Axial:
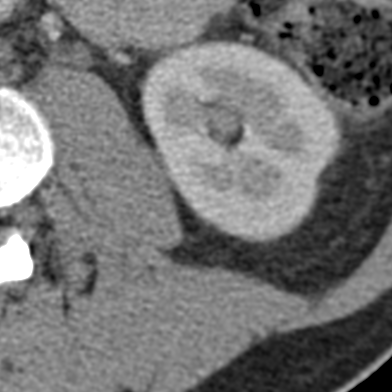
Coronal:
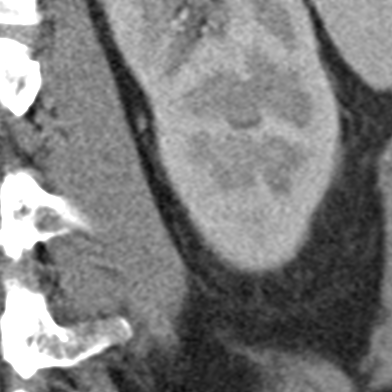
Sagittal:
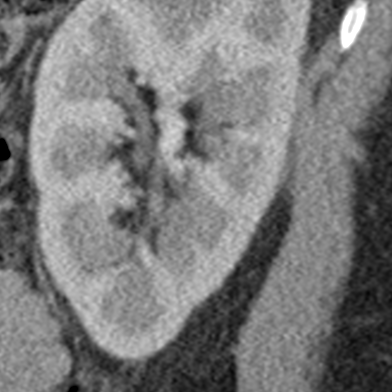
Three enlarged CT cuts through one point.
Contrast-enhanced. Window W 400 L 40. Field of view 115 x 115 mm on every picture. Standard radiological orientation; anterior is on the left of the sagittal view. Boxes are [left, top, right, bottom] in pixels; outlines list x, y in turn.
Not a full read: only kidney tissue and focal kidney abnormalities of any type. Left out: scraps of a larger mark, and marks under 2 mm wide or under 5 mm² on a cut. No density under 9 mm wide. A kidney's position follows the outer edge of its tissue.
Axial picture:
The left renal parenchyma is at [140, 39, 343, 243], cut through its lower pole.
The left kidney shows no marked lesion here.
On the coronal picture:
Left kidney tissue: [96, 0, 343, 275] (partly outside the picture).
The left kidney shows no marked lesion here.
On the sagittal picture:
The left renal parenchyma is at [26, 0, 314, 369] (cut off by the picture's edge).
No lesion is recorded in the left kidney on this cut.